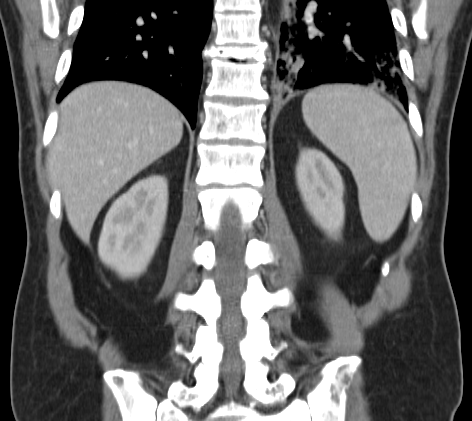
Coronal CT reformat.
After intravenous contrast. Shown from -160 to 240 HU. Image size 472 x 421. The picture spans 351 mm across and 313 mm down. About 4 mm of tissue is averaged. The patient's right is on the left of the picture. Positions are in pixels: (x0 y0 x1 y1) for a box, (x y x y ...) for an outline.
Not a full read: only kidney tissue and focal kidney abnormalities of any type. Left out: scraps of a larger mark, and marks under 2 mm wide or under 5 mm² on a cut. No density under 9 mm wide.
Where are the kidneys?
The right renal parenchyma is at (96 172 169 280). Left kidney tissue: (294 146 347 240).
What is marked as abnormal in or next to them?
No focal abnormality is marked in either kidney on this image.